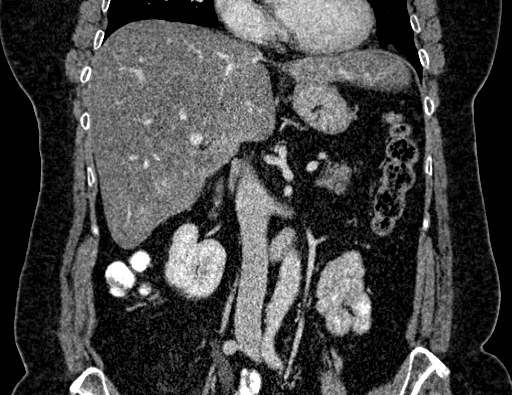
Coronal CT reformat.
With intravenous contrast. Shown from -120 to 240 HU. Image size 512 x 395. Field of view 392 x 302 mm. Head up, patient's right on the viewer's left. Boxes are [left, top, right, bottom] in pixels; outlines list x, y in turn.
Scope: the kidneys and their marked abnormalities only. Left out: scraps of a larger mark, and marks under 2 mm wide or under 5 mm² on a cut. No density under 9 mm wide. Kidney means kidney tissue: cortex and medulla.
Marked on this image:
Right kidney [163, 223, 228, 300]. No left kidney on this image.